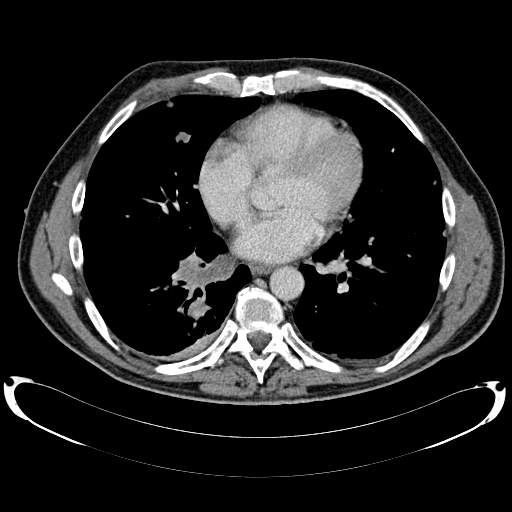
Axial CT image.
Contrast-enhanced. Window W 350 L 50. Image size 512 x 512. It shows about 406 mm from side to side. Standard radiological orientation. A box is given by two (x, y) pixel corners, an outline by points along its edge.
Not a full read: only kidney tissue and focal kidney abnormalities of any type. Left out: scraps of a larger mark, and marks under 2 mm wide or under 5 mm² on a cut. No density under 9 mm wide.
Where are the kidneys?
No kidney is on this slice, which lies roughly 11 cm above the level of the kidneys.
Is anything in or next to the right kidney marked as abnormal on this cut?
No.
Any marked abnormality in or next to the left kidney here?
No.